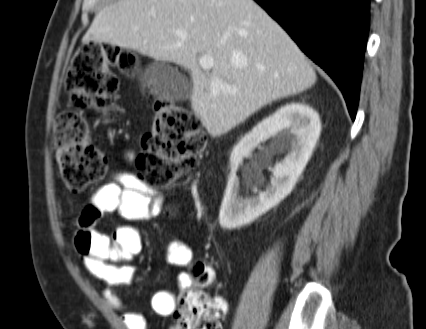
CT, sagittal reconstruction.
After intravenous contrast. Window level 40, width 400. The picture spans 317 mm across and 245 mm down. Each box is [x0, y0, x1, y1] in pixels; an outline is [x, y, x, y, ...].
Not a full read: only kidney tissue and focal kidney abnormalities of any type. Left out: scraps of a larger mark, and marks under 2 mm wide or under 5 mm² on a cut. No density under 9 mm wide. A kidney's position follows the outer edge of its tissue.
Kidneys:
Right kidney tissue: [217, 101, 322, 231].
No focal abnormality is recorded in the right kidney on this cut.